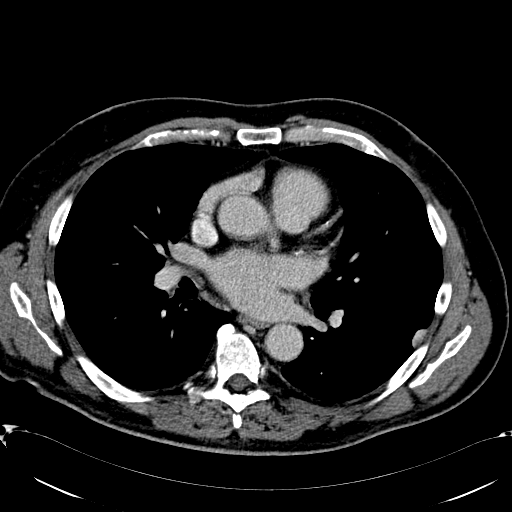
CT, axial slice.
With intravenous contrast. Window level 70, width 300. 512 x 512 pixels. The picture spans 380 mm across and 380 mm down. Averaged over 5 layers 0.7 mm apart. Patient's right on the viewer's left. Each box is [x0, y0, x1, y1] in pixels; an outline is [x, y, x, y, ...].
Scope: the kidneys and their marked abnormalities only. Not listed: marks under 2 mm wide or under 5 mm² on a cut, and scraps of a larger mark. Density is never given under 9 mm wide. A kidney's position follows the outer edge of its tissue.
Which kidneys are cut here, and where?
The slice lies above the level of the kidney, by roughly 15 cm; no kidney tissue is cut.
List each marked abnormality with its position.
None.